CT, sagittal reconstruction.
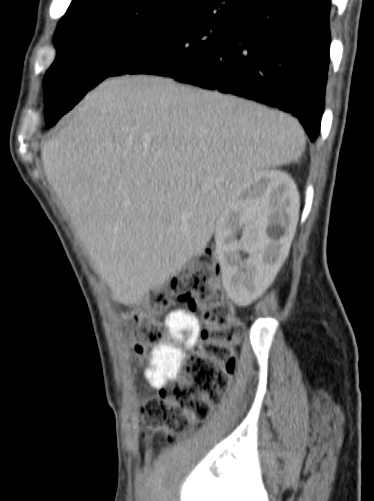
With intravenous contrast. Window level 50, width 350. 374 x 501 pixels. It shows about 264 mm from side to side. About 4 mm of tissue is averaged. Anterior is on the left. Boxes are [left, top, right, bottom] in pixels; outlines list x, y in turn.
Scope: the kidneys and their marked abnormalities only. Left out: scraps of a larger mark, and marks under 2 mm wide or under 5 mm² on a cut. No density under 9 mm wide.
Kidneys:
Right kidney tissue: [213, 168, 302, 309].
- 14 mm abnormality of the right kidney, posterior middle third, at [265, 222, 287, 241]; attenuation near 15 HU, close to water in density, lower than the kidney tissue beside it (about 100 HU).